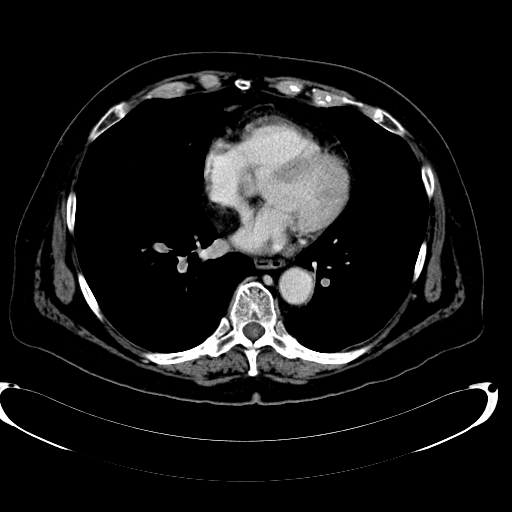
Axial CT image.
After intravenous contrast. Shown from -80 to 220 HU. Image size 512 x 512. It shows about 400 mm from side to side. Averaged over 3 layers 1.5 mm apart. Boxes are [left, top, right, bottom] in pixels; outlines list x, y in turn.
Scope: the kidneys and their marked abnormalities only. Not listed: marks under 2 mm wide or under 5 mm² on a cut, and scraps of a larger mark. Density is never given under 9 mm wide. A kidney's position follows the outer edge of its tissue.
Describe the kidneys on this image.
No kidney is on this slice, which lies about 11 cm above the level of the kidneys.